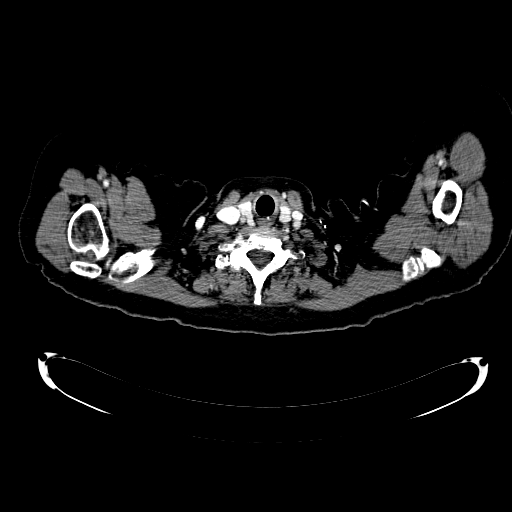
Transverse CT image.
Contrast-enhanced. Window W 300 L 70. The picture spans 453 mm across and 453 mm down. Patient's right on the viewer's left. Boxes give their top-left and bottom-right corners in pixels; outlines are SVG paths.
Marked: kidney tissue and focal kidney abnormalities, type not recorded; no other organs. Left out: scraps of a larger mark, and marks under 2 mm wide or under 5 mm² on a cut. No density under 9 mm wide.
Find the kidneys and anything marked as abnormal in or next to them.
This slice is roughly 28 cm above the level of the kidneys and shows no kidney.